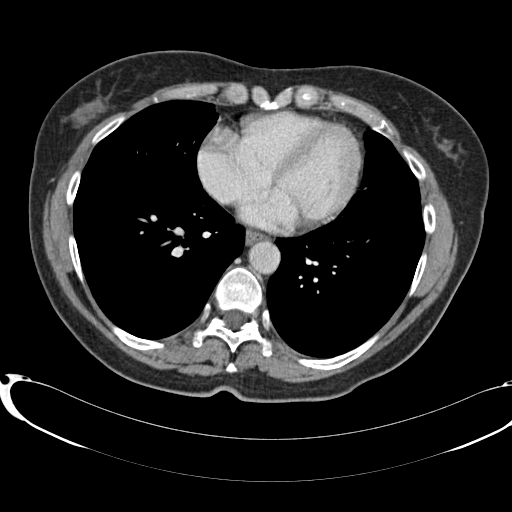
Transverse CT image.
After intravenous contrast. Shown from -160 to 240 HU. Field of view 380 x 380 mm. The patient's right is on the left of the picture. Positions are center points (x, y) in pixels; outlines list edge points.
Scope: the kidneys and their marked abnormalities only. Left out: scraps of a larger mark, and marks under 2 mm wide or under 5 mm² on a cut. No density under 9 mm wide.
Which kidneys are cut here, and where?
The slice lies above the level of the kidneys, by roughly 11 cm; no kidney tissue is cut.
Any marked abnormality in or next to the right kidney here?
No.
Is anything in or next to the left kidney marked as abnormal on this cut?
No.